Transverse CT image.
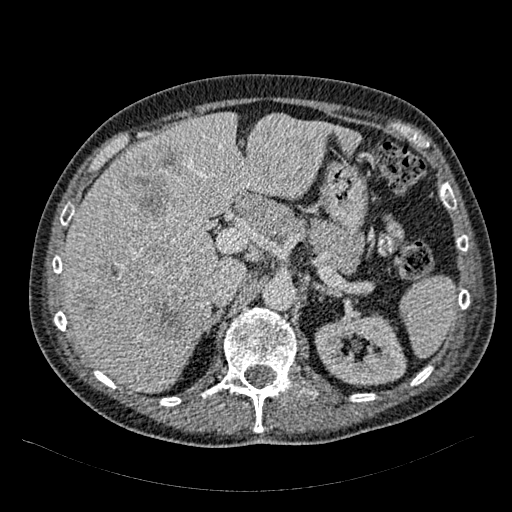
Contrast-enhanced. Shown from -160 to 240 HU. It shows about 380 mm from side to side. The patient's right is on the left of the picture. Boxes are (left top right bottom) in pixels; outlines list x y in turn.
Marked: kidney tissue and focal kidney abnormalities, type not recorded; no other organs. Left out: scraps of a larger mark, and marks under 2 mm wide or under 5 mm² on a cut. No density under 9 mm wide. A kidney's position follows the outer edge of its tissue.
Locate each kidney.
The right kidney is not seen on this cut. The left renal parenchyma is at (312 315 407 388).
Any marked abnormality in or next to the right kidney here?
No.
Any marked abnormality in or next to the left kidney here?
No. The left kidney shows no marked focal lesion here.